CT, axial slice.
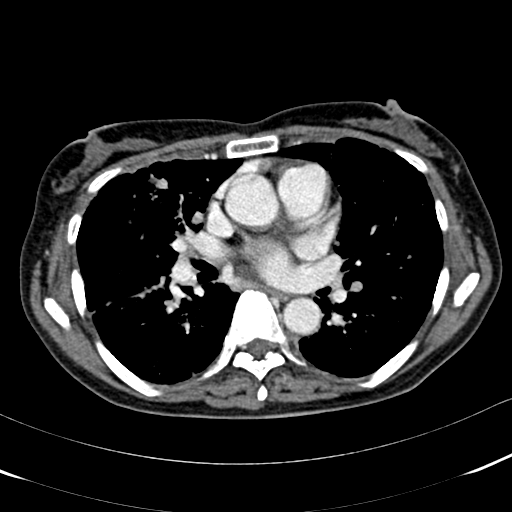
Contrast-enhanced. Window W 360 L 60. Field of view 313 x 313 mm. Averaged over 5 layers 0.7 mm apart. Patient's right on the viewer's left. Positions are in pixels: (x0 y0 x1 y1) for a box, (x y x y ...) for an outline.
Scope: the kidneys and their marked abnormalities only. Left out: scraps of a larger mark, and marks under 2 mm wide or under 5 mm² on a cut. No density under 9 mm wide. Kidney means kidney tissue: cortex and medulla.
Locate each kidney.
This slice is about 10 cm above the level of the kidneys and shows no kidney.
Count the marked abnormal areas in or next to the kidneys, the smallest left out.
None.